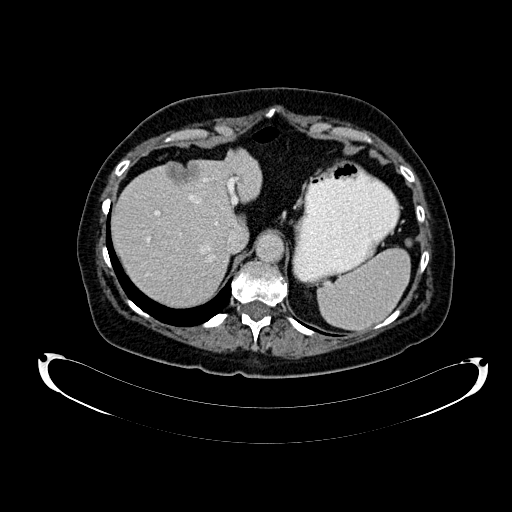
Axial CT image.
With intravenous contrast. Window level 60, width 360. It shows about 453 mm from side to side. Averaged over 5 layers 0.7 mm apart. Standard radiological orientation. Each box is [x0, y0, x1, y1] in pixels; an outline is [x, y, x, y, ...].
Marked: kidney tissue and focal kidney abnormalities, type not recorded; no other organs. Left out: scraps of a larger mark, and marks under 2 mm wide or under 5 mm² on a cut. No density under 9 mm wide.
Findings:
This slice is less than 3 cm above the level of the kidneys and shows no kidney.